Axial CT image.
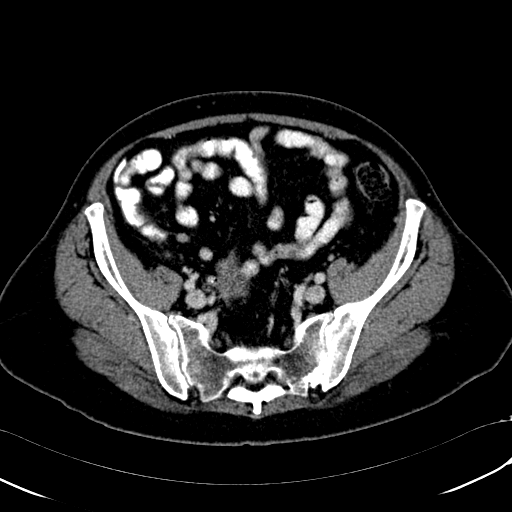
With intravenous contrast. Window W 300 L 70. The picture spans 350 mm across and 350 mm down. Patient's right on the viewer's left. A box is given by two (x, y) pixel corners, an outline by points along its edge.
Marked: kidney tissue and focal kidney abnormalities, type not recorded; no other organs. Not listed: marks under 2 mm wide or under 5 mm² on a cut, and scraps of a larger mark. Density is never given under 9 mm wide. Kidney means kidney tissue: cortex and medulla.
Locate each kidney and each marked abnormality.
This slice is roughly 8 cm below the level of the kidneys and shows no kidney.